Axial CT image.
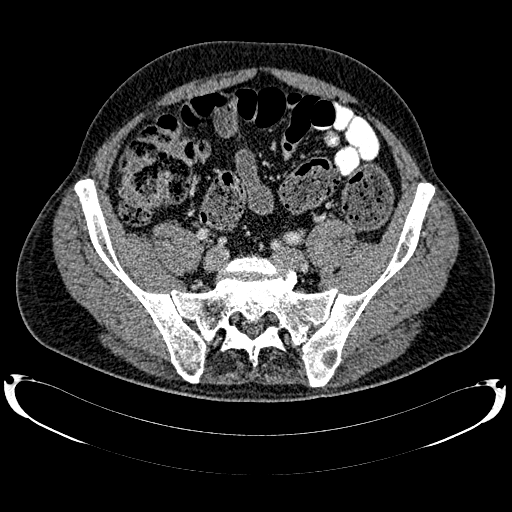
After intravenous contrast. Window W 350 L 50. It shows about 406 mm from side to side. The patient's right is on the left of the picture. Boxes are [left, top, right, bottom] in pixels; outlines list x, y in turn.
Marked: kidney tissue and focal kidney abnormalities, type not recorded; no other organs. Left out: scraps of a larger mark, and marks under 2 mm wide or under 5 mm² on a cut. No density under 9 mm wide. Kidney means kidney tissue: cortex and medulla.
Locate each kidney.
The slice lies below the level of the kidneys, by about 8 cm; no kidney tissue is cut.
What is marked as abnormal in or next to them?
None.